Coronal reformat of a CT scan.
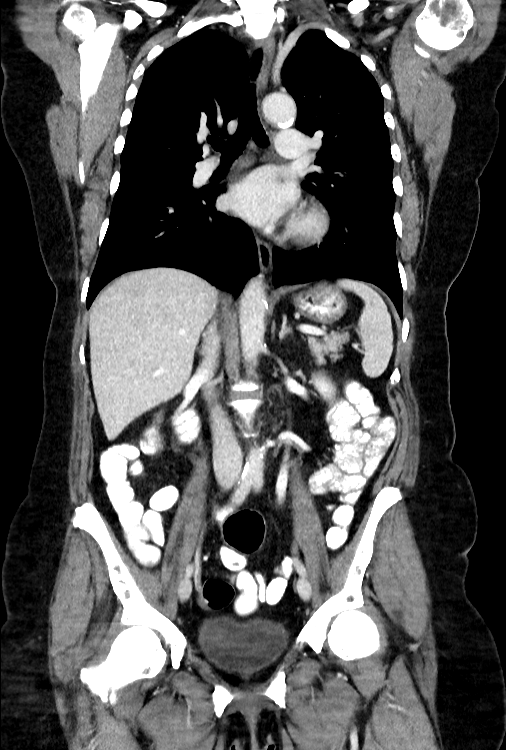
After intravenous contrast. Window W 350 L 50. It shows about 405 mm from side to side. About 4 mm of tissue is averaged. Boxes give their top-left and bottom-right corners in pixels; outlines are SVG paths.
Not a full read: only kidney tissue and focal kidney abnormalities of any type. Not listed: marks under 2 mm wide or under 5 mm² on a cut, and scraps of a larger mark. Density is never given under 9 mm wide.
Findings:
Right kidney tissue: x1=142 y1=430 x2=164 y2=453. Left kidney tissue: x1=313 y1=375 x2=336 y2=402.
No focal lesion is recorded in either kidney on this cut.